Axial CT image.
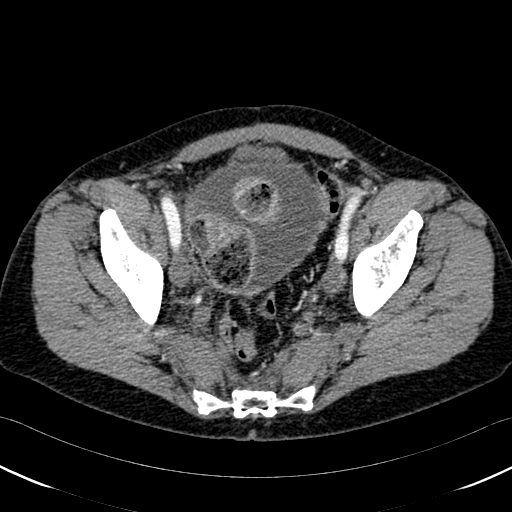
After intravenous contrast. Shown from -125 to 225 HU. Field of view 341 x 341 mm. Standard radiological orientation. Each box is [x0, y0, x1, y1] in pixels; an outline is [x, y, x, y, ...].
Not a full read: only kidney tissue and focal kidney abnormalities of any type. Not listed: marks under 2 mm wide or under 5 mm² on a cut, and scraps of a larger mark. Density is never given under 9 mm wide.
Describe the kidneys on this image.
The slice lies below the level of the kidneys, by roughly 14 cm; no kidney tissue is cut.